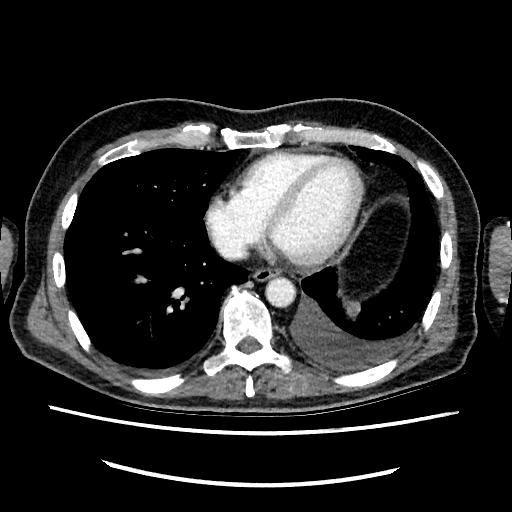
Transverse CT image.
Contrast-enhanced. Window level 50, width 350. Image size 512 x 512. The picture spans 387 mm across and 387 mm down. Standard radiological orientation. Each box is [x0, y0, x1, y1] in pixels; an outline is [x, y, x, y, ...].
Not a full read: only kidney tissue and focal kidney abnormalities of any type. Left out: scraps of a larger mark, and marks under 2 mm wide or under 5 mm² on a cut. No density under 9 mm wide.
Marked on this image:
This slice is roughly 9 cm above the level of the kidney and shows no kidney.